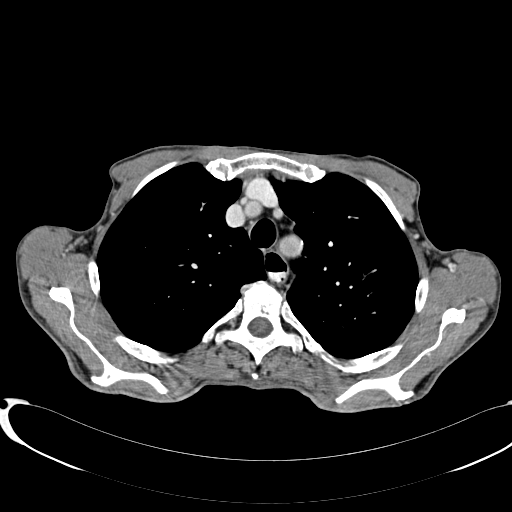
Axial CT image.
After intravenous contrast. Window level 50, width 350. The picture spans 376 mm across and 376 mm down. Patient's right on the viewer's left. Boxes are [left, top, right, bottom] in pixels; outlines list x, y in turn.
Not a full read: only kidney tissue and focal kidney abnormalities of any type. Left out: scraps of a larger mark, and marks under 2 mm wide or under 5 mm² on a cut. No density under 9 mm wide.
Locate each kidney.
No kidney is on this slice, which lies about 20 cm above the level of the kidneys.
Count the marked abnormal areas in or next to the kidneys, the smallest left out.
None.